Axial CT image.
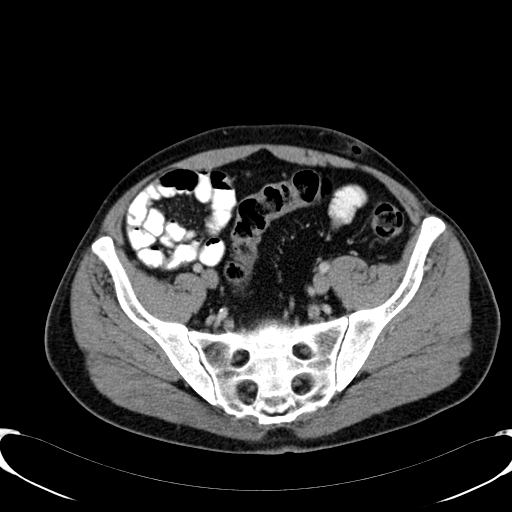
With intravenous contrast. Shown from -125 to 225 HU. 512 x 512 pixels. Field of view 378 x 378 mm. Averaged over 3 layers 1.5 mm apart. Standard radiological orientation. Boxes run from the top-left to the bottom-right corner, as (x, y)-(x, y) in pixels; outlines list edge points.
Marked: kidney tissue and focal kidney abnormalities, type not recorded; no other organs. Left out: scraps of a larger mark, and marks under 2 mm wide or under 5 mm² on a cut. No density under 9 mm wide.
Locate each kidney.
The slice lies below the level of the kidney, by about 7 cm; no kidney tissue is cut.
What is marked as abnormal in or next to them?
None.